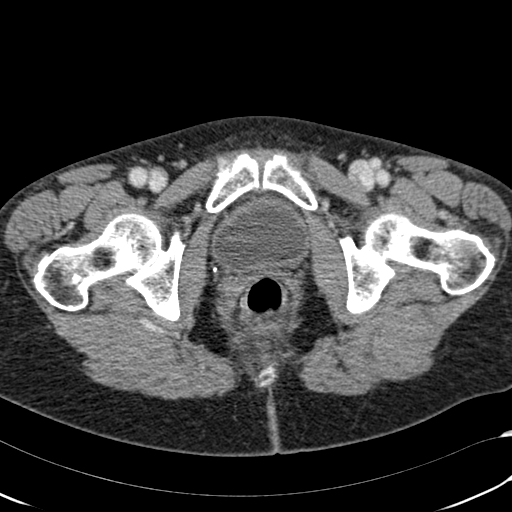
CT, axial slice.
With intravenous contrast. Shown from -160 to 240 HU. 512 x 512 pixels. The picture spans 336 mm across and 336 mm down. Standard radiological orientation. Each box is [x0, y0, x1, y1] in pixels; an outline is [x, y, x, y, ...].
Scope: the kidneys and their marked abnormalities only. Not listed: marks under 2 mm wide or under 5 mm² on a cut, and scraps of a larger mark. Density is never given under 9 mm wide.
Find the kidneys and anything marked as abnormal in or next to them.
The slice lies below the level of the kidneys, by about 17 cm; no kidney tissue is cut.